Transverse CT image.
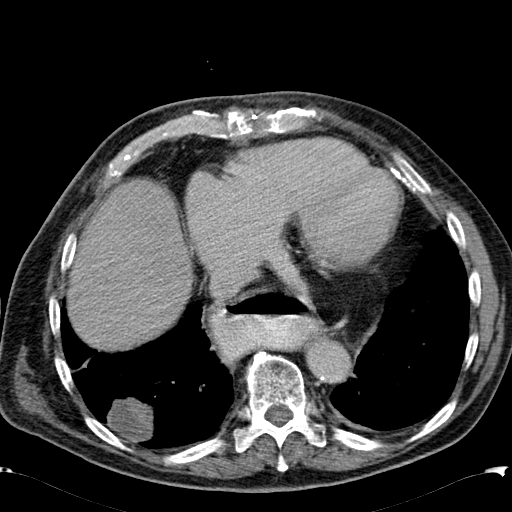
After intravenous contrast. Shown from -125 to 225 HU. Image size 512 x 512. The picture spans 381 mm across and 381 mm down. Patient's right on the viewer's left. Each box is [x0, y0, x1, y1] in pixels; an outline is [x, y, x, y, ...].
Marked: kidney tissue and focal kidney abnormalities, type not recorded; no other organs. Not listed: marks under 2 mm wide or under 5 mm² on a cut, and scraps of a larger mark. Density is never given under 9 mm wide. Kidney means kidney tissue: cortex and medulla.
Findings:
The slice lies above the level of the kidneys, by about 6 cm; no kidney tissue is cut.